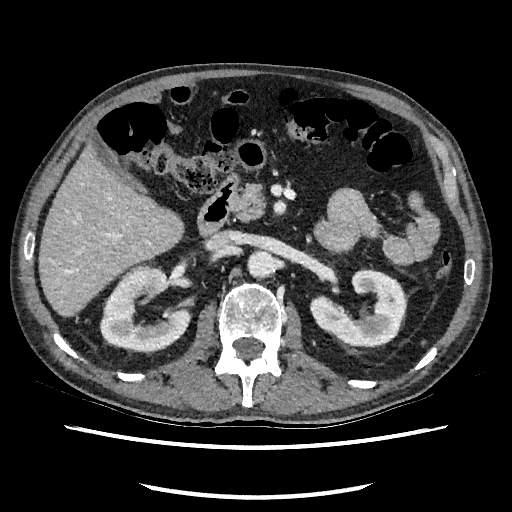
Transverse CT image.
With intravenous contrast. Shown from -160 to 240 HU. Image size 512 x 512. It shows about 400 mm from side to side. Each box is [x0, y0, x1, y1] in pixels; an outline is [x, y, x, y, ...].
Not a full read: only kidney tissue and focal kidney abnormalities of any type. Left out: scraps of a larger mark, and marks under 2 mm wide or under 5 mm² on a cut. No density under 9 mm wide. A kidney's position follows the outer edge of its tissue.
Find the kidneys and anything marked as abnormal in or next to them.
The right renal parenchyma is at [99, 266, 193, 353]; the slice crosses its mid portion. The left renal parenchyma is at [309, 268, 408, 349], cut through its mid portion.
Left renal focal lesion, at [388, 298, 394, 303]; under 5 mm on this cut.
No focal abnormality is marked in the right kidney on this image.